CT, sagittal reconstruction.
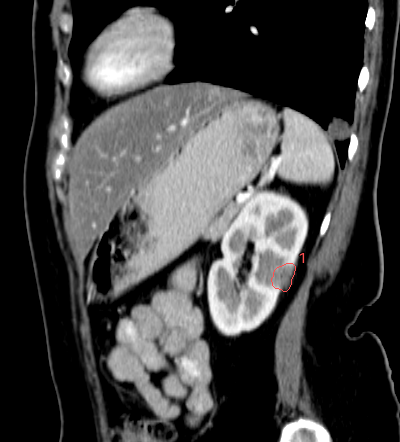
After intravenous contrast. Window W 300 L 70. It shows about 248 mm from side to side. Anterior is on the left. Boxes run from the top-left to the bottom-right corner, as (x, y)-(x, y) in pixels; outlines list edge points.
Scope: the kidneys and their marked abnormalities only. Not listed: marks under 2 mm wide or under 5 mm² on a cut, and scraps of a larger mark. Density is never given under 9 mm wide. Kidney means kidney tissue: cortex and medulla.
Left kidney tissue: outline (261, 191) (270, 191) (278, 195) (287, 197) (298, 203) (304, 211) (308, 220) (307, 234) (295, 263) (293, 265) (287, 265) (276, 271) (273, 281) (275, 286) (281, 289) (276, 300) (274, 308) (269, 316) (257, 328) (251, 331) (242, 331) (235, 336) (227, 336) (219, 331) (209, 311) (207, 295) (208, 273) (213, 263) (223, 257) (221, 249) (222, 237) (248, 201).
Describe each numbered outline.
1. Focal abnormality of the left kidney, posterior middle third, 17 by 13 mm, average density 75 HU, darker than the nearby kidney tissue (about 115 HU).